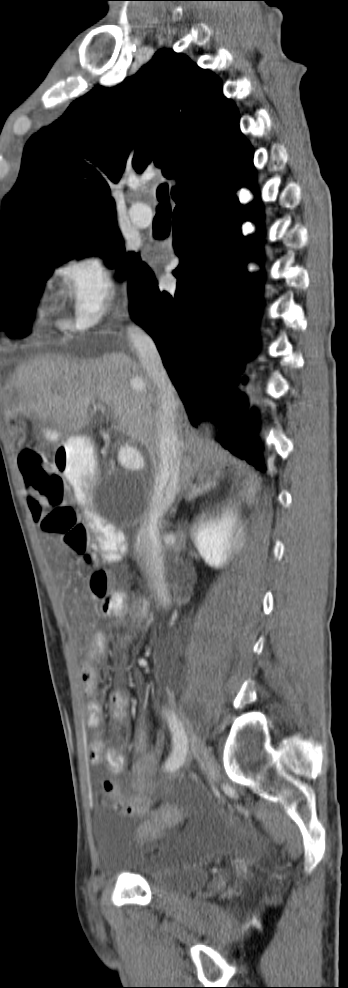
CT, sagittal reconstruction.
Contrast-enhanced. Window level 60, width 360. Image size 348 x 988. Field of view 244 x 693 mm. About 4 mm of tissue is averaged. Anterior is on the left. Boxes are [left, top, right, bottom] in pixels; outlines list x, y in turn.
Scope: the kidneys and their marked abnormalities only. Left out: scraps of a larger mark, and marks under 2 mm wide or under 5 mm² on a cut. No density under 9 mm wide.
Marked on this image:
Right kidney tissue: outline [227, 511, 234, 513, 237, 516, 237, 532, 235, 534, 234, 545, 227, 560, 220, 567, 211, 567, 200, 554, 198, 546, 195, 542, 195, 531, 203, 522, 209, 519, 214, 519, 216, 521, 224, 515].
No lesion is recorded in the right kidney on this cut.